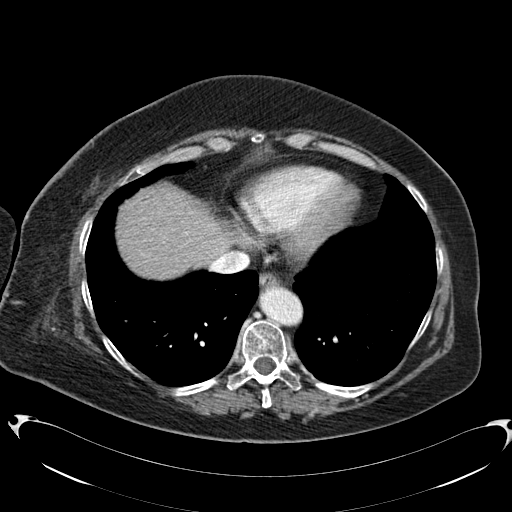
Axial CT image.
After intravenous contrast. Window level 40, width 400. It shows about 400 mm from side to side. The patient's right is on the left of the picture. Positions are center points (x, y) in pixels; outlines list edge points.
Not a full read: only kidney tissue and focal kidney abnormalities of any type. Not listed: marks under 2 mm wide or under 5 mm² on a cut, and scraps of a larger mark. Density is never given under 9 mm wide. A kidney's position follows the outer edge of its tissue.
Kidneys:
This slice is roughly 7 cm above the level of the kidneys and shows no kidney.